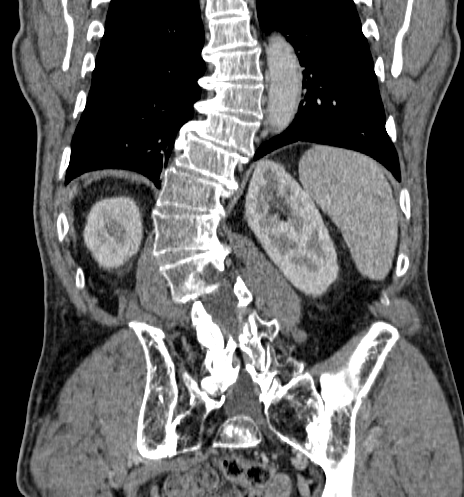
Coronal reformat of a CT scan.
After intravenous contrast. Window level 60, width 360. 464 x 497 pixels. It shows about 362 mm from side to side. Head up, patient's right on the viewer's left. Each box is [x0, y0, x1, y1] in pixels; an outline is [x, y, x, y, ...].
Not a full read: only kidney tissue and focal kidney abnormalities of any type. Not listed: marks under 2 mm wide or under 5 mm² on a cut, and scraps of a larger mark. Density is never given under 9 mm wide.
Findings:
Right kidney tissue: outline [110, 198, 127, 198, 129, 200, 133, 200, 138, 207, 142, 223, 142, 238, 139, 243, 138, 251, 128, 263, 113, 271, 98, 265, 96, 260, 87, 248, 86, 241, 84, 240, 84, 229, 87, 224, 87, 217, 90, 214, 92, 208, 101, 200, 108, 200]. Left kidney tissue: outline [263, 161, 275, 161, 281, 165, 297, 181, 297, 183, 302, 187, 303, 191, 308, 194, 333, 241, 335, 250, 337, 252, 339, 275, 337, 280, 329, 289, 318, 298, 304, 294, 301, 290, 293, 286, 279, 268, 271, 261, 262, 247, 260, 241, 251, 230, 251, 228, 248, 226, 246, 219, 246, 194, 250, 187, 253, 173, 256, 170, 257, 166].
No focal abnormality is marked in either kidney on this image.